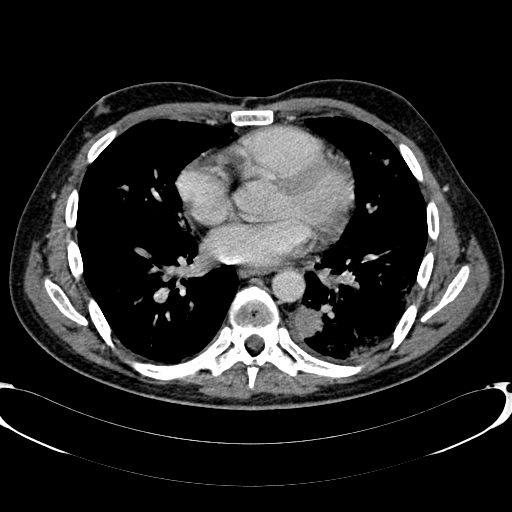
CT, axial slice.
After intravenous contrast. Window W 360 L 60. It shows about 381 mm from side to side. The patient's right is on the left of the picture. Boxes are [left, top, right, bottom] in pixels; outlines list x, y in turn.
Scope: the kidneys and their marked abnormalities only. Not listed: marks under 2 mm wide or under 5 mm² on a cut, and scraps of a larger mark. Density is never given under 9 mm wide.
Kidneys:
The slice lies above the level of the kidneys, by about 10 cm; no kidney tissue is cut.